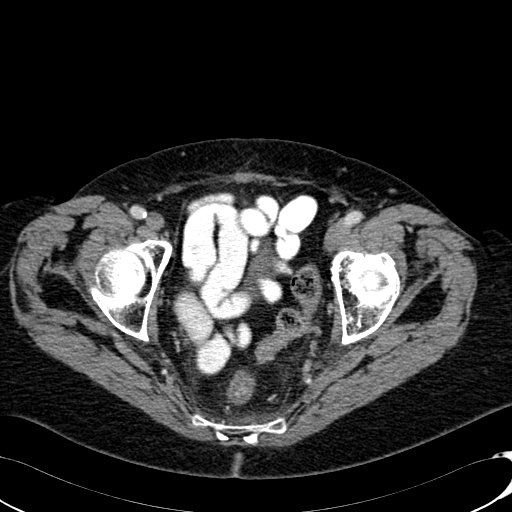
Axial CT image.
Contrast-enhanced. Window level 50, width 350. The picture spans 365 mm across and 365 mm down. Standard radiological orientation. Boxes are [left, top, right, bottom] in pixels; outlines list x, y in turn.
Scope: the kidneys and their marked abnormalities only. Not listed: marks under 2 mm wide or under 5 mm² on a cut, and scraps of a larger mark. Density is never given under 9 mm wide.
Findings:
This slice is about 12 cm below the level of the kidneys and shows no kidney.